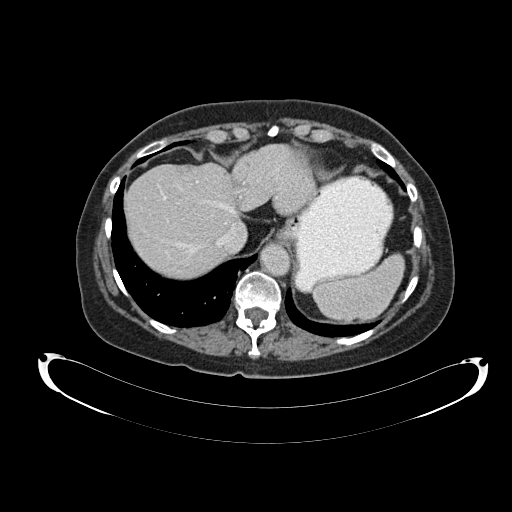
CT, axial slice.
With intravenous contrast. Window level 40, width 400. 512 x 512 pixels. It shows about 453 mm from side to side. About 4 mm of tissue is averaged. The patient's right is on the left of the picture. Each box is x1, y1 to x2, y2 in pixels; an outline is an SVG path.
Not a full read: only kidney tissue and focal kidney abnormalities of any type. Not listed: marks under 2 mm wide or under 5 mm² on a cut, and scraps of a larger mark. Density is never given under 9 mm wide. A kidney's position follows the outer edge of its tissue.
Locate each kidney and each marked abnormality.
No kidney is on this slice, which lies roughly 4 cm above the level of the kidneys.